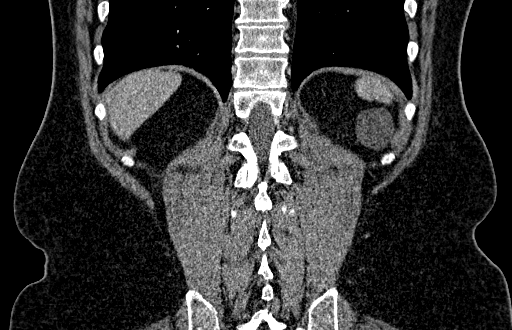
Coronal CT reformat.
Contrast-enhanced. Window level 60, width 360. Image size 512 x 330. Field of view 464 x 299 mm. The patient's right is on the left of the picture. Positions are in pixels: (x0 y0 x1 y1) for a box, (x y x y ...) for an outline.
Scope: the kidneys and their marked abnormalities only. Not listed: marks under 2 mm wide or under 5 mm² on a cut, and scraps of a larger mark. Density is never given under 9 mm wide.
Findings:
The right kidney is not seen on this cut. No left kidney tissue is outlined on this cut, only the lesion.
- Lesion of the left kidney, 38 mm, outline (372 107 384 108 391 115 393 126 395 128 395 134 394 139 392 141 389 141 385 147 369 147 362 144 357 137 358 116 364 110); average density 0 HU.